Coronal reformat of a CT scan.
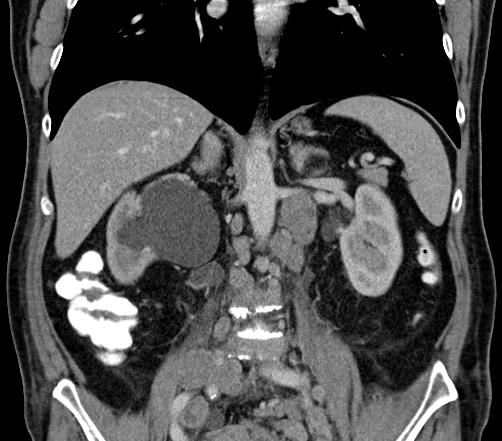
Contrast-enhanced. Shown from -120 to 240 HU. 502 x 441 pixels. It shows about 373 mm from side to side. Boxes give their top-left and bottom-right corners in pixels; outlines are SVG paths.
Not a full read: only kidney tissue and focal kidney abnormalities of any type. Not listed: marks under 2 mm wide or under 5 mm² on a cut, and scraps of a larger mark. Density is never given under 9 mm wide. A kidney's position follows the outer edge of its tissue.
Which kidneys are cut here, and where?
The right renal parenchyma is at x1=105 y1=190 x2=154 y2=285. The left renal parenchyma is at x1=338 y1=182 x2=405 y2=299.
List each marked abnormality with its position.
No focal abnormality is marked in either kidney on this image.